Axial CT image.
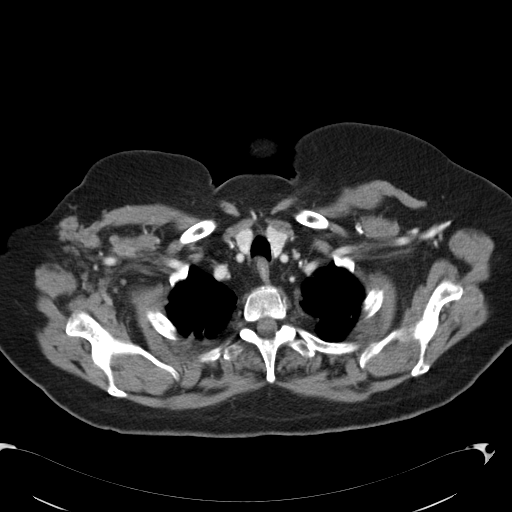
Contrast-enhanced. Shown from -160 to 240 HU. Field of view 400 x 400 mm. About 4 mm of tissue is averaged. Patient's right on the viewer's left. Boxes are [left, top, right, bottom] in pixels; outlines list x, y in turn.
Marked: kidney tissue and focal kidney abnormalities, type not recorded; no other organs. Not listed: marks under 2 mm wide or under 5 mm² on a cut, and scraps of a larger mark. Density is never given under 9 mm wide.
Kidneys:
No kidney is on this slice, which lies roughly 23 cm above the level of the kidneys.